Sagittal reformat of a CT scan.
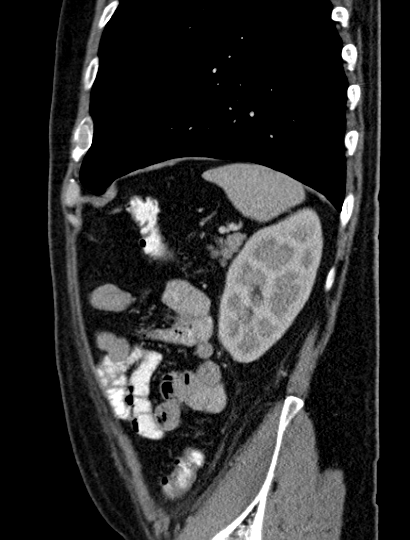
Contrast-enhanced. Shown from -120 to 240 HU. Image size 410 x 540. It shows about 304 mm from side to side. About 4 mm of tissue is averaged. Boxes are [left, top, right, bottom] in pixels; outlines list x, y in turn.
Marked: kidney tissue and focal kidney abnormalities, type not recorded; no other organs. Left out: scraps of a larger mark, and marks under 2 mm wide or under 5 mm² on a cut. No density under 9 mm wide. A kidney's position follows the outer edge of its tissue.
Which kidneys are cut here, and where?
Left kidney tissue: [217, 207, 325, 365].
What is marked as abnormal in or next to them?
No focal abnormality is marked in the left kidney on this image.